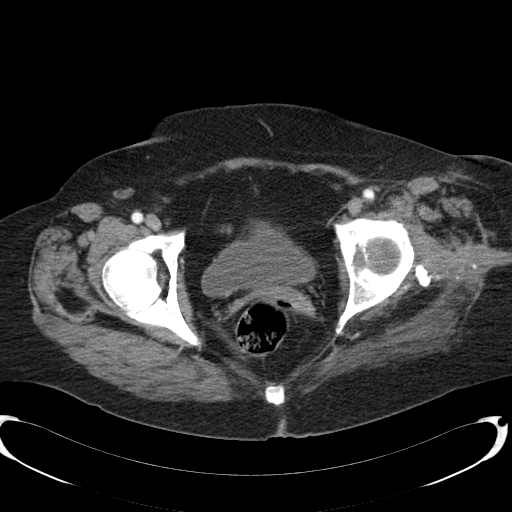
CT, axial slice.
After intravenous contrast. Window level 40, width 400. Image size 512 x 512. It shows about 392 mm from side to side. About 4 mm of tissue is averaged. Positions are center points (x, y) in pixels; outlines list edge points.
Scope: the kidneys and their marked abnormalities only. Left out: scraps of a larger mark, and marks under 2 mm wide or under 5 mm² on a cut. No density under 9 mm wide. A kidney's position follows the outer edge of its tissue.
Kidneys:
This slice is about 18 cm below the level of the kidneys and shows no kidney.